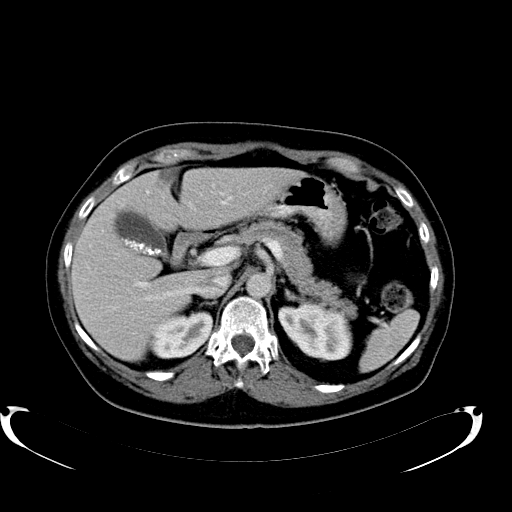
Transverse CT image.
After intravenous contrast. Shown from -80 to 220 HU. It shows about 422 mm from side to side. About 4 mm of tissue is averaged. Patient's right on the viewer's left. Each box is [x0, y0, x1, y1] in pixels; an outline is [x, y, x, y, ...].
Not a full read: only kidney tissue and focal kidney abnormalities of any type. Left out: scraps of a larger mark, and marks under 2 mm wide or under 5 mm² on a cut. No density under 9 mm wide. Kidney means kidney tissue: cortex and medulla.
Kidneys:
The right renal parenchyma is at [152, 311, 214, 360]; the slice crosses its upper pole. The left renal parenchyma is at [276, 301, 354, 362]; the slice crosses its upper pole.
No focal lesion is recorded in either kidney on this cut.